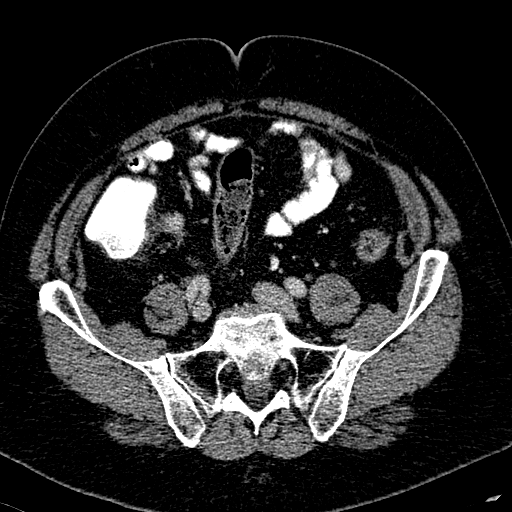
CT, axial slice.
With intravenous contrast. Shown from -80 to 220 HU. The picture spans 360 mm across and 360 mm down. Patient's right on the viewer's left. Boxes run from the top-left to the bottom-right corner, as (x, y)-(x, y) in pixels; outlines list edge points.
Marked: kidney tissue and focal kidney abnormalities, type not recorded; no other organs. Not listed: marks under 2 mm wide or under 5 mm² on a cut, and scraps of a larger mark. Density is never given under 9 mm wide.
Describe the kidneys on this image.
This slice is about 8 cm below the level of the kidneys and shows no kidney.